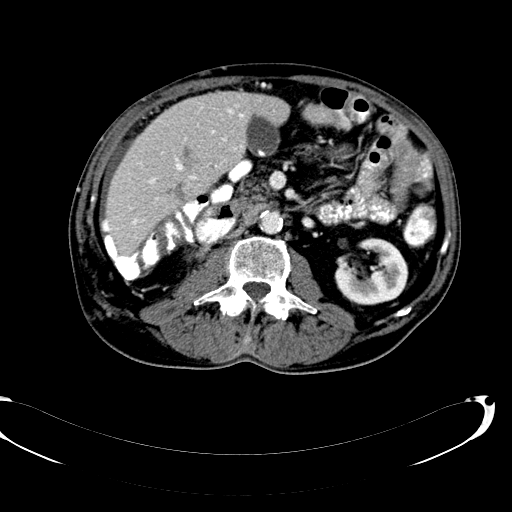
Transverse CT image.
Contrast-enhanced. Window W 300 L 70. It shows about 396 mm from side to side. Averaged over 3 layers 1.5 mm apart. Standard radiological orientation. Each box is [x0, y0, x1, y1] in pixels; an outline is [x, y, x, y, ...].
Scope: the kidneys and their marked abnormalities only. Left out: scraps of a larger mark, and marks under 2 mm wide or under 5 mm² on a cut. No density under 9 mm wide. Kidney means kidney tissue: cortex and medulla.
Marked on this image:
There is no right kidney. Left kidney [333, 236, 410, 306].
No abnormality is recorded in the left kidney on this cut.